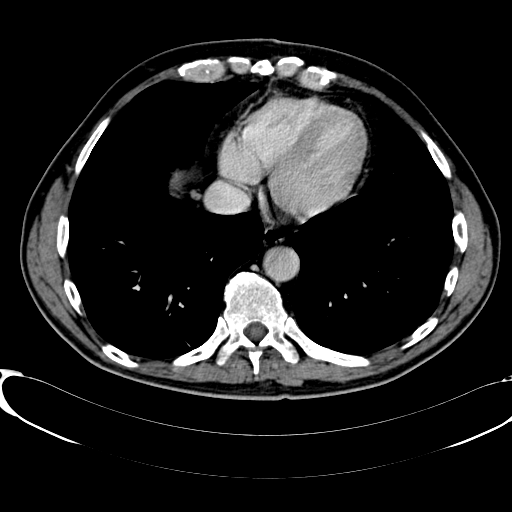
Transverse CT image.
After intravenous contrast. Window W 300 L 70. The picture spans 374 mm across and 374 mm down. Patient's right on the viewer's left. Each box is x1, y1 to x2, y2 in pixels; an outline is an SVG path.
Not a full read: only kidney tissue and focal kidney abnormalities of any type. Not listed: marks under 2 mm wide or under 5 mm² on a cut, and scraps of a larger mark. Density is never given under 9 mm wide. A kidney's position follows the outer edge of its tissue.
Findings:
The slice lies above the level of the kidneys, by roughly 6 cm; no kidney tissue is cut.